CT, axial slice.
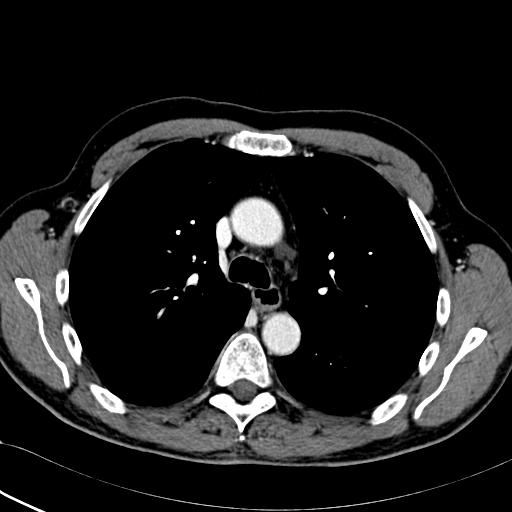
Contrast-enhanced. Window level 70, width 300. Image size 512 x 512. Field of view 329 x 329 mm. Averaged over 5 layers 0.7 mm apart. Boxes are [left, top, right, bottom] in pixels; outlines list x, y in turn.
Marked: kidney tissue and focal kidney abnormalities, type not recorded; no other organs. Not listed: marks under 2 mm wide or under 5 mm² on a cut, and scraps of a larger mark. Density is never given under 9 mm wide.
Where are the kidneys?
This slice is about 18 cm above the level of the kidney and shows no kidney.
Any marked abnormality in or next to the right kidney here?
No.
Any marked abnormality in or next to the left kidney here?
No.